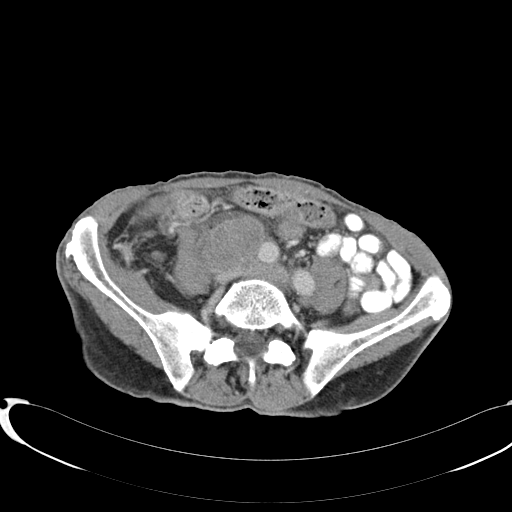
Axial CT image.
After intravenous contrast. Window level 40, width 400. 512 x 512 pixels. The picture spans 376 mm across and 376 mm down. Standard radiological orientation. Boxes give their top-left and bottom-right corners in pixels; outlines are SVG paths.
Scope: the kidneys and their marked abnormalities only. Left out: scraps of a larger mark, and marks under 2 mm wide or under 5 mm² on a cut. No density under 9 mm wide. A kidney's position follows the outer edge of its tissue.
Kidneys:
This slice is roughly 7 cm below the level of the kidneys and shows no kidney.